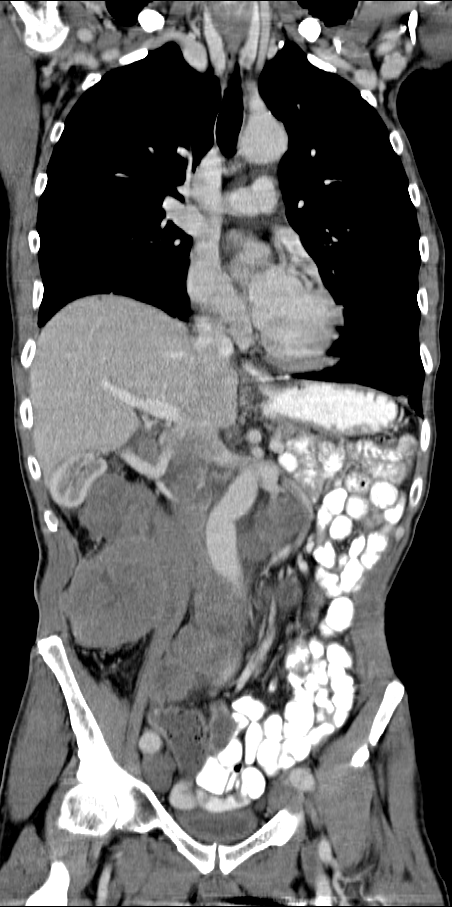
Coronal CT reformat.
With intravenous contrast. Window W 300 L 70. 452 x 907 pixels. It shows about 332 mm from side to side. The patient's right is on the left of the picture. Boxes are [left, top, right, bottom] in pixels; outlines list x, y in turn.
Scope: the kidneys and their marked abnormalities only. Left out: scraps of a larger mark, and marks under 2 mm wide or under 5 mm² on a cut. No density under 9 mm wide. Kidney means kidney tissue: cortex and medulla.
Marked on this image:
Right kidney tissue: [45, 449, 109, 515]. No left kidney on this image.
No lesion is recorded in the right kidney on this cut.